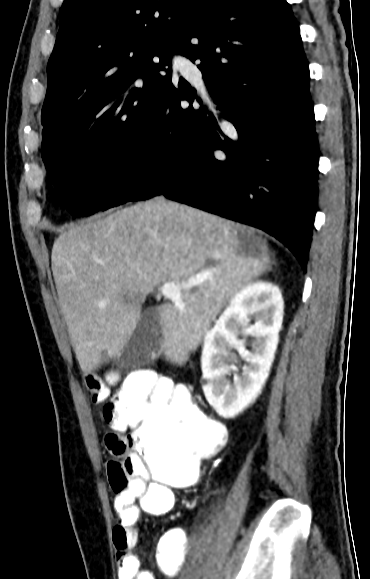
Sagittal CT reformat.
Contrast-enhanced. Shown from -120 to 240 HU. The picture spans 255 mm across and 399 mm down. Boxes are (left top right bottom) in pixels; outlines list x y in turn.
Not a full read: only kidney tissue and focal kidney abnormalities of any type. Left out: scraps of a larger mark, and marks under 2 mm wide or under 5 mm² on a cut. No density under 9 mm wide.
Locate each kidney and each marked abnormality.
Right kidney (199 280 285 421).
The right kidney has a lesion of 6 by 6 mm, anterior lower pole, at (199 376 210 387).